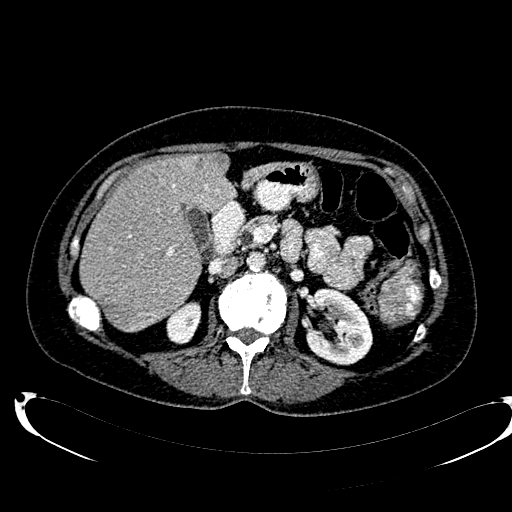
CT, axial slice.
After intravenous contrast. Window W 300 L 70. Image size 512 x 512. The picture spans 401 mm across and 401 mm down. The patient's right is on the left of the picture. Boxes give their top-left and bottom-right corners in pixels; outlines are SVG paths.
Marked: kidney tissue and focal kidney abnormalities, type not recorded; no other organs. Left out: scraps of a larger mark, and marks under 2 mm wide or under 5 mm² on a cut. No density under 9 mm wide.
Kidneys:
Right kidney tissue: x1=166 y1=303 x2=203 y2=344, at the level of its upper third. The left renal parenchyma is at x1=305 y1=287 x2=375 y2=366; the slice crosses its middle third.
No focal abnormality is marked in either kidney on this image.